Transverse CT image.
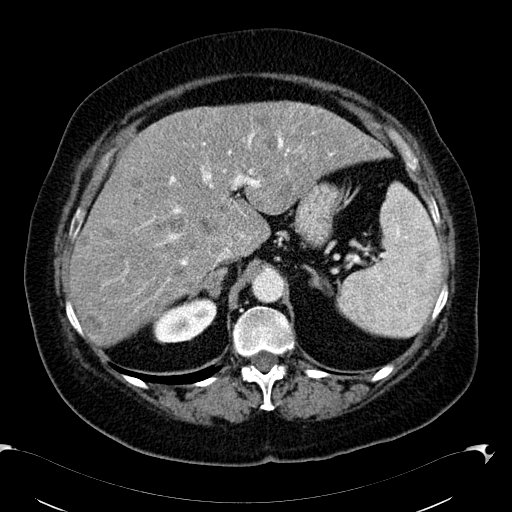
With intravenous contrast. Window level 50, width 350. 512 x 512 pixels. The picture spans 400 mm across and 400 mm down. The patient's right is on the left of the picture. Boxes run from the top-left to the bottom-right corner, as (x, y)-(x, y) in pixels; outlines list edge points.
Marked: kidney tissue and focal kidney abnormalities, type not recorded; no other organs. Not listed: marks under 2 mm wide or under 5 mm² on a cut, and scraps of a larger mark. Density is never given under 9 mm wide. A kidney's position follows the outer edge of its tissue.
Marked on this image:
The right renal parenchyma is at (154, 299)-(219, 345), at the level of its upper third. The left kidney is not seen on this cut.
No focal abnormality is marked in the right kidney on this image.